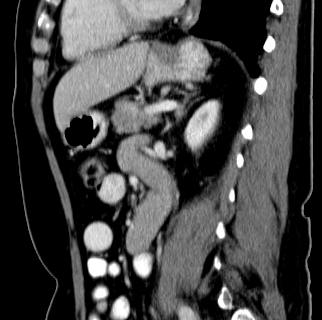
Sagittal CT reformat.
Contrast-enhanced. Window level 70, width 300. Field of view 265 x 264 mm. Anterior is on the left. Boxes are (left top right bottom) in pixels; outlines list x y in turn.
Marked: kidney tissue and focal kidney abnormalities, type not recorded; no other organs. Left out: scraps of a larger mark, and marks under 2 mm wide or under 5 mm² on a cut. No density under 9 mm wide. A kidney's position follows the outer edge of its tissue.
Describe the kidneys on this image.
Left kidney tissue: outline (211 99 216 99 221 106 220 118 218 120 216 131 199 152 193 153 184 141 184 132 194 112 204 102 207 102).
No focal abnormality is marked in the left kidney on this image.